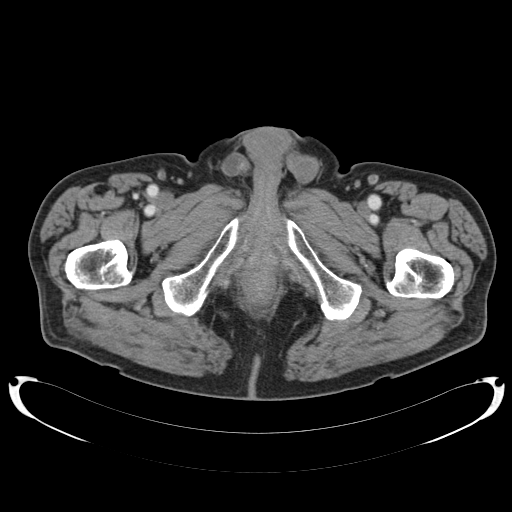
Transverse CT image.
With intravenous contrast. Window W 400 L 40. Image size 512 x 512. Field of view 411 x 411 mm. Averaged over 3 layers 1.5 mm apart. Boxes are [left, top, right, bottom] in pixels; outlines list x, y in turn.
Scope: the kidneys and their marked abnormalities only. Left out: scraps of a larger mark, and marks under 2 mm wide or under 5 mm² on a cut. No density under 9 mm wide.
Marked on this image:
This slice is roughly 21 cm below the level of the kidneys and shows no kidney.